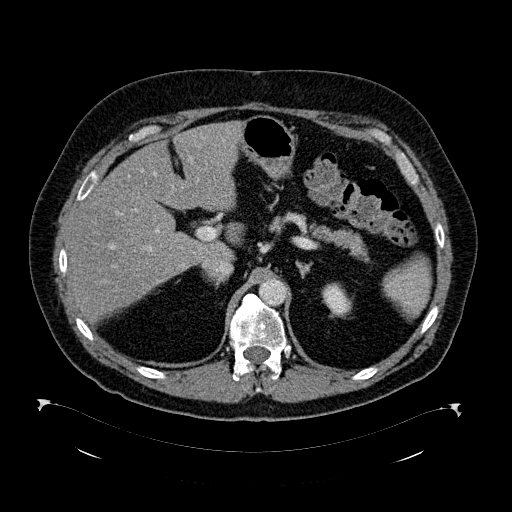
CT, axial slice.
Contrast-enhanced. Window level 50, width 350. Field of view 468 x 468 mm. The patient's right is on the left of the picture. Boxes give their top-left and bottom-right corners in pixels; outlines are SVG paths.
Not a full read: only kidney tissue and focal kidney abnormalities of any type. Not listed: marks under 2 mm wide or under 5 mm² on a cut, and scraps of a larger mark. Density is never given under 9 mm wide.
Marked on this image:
No right kidney on this image. Left kidney tissue: outline M332 284L341 285L349 296L351 304V311L349 314L339 315L331 310L327 305V302L324 295V289L328 285Z; the slice crosses its upper third.
No focal abnormality is marked in the left kidney on this image.